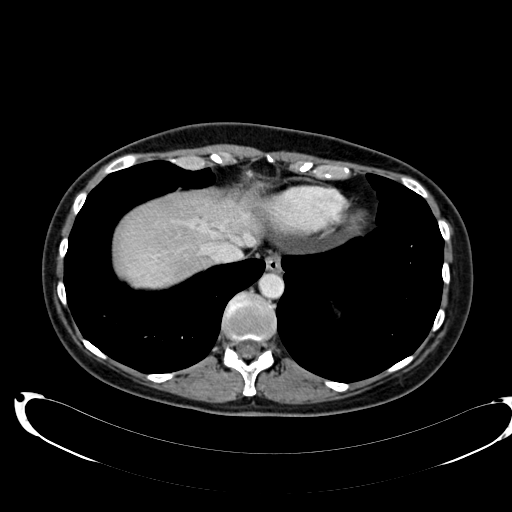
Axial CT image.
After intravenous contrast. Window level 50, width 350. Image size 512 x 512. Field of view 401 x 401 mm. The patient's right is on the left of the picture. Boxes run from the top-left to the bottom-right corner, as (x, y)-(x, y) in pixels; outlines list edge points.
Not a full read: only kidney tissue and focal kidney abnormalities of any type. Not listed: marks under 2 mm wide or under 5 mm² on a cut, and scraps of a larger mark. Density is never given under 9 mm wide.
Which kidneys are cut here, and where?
No kidney is on this slice, which lies about 4 cm above the level of the kidneys.
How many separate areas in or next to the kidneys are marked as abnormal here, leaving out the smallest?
None.